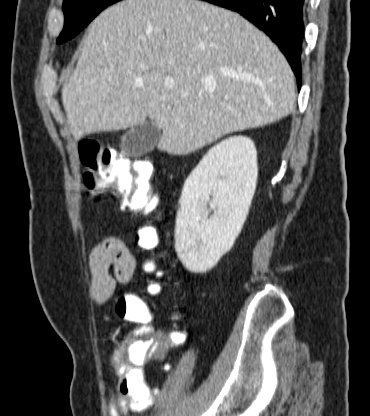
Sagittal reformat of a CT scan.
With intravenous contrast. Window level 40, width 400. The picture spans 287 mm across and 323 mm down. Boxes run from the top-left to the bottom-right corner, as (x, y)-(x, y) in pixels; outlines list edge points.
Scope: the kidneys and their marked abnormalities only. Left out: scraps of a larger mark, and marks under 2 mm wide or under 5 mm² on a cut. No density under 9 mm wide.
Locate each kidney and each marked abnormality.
Right kidney (173, 135)-(260, 275).
No focal lesion is recorded in the right kidney on this cut.